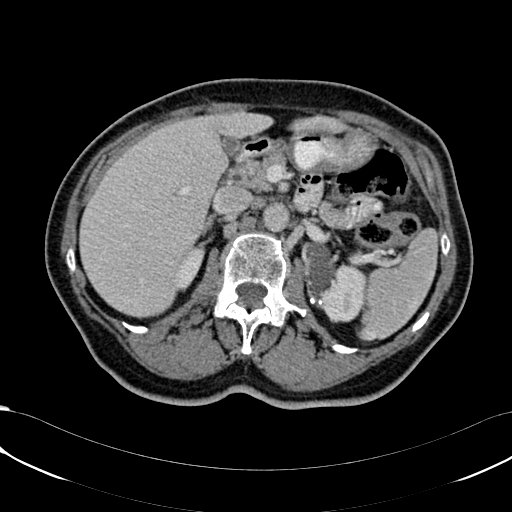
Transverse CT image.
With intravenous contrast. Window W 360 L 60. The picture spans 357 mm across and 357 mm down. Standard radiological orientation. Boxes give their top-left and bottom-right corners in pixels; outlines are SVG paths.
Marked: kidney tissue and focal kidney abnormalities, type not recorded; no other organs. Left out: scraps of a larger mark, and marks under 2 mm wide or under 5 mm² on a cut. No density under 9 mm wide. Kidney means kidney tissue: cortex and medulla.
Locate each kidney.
Right kidney tissue: x1=174 y1=248 x2=206 y2=290, at the level of its upper pole. The left renal parenchyma is at x1=318 y1=266 x2=365 y2=323, cut through its upper pole.
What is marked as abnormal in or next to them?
No lesion is recorded in either kidney on this cut.